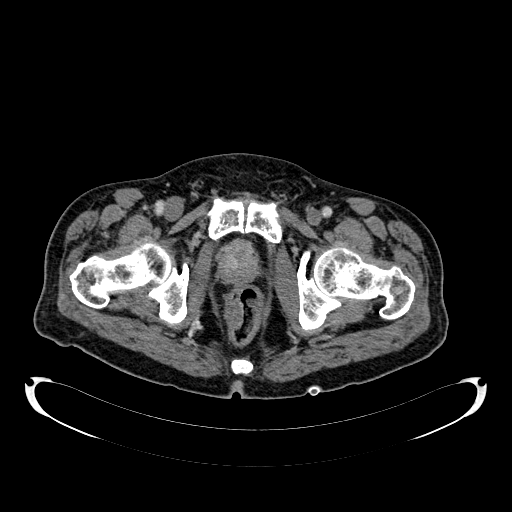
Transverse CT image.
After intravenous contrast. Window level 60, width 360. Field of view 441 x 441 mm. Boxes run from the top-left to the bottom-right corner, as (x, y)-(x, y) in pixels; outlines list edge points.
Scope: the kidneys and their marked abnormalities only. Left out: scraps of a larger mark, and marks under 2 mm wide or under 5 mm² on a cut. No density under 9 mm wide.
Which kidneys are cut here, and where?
This slice is about 13 cm below the level of the kidneys and shows no kidney.
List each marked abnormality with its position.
None.